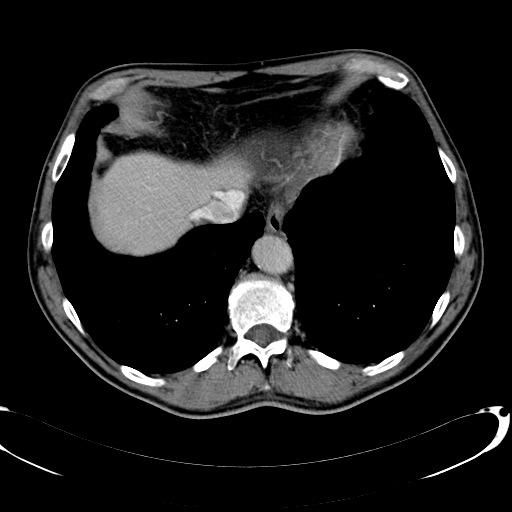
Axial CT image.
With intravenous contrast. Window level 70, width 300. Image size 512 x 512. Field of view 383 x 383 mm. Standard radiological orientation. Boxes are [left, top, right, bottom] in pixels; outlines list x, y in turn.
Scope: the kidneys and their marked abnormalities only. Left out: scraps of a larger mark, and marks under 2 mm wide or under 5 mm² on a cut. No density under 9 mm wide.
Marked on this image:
No kidney is on this slice, which lies roughly 5 cm above the level of the kidneys.